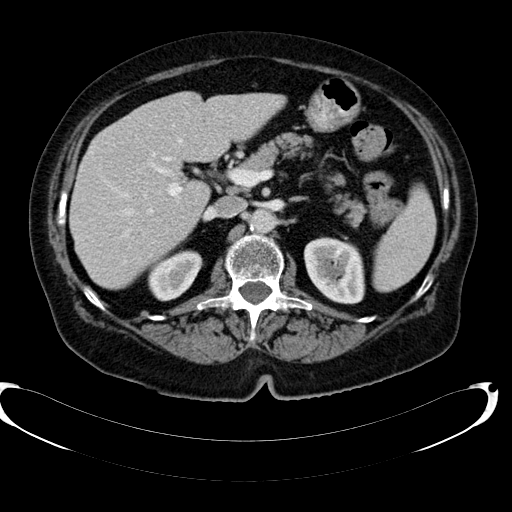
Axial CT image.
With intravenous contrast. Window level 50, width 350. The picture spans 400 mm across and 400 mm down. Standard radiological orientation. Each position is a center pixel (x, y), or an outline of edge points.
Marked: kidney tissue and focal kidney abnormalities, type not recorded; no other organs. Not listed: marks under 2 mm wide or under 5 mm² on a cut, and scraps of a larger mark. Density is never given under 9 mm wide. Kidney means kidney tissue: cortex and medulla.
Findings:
Right kidney tissue: outline (187, 251) (198, 253) (202, 259) (200, 266) (201, 267) (198, 271) (195, 280) (189, 286) (187, 291) (177, 298) (173, 298) (172, 300) (163, 302) (159, 300) (152, 293) (150, 284) (148, 283) (148, 276) (150, 275) (151, 270) (159, 262) (168, 259) (169, 257) (176, 255) (179, 252), cut through its upper pole. Left kidney tissue: outline (319, 238) (338, 239) (341, 242) (352, 244) (357, 248) (362, 259) (362, 264) (364, 265) (365, 280) (364, 298) (360, 302) (354, 304) (343, 304) (340, 302) (330, 300) (312, 282) (310, 276) (308, 275) (304, 254) (307, 244), at the level of its upper pole.
Right renal focal abnormality, at center (201, 264); seen only at its margin on this cut.